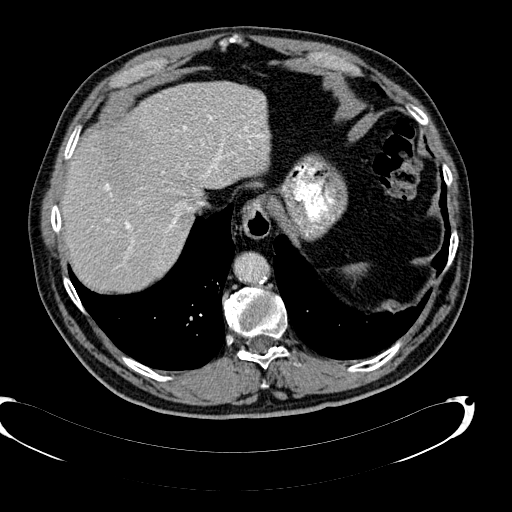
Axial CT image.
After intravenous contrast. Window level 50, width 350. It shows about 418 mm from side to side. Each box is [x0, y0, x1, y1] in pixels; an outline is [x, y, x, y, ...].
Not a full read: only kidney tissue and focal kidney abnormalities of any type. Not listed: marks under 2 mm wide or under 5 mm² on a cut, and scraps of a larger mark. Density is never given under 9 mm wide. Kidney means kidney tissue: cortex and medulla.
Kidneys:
No kidney is on this slice, which lies roughly 6 cm above the level of the kidneys.